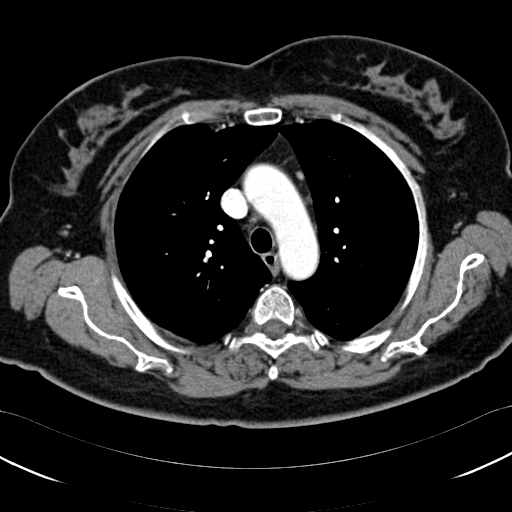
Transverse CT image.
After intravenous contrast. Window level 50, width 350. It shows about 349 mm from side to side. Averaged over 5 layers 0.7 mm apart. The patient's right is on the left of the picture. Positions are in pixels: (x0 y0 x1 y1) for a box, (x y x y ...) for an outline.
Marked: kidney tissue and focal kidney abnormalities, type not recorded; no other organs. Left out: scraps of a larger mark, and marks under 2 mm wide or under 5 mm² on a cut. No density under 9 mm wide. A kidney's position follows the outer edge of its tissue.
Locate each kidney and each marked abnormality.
The slice lies above the level of the kidneys, by roughly 15 cm; no kidney tissue is cut.